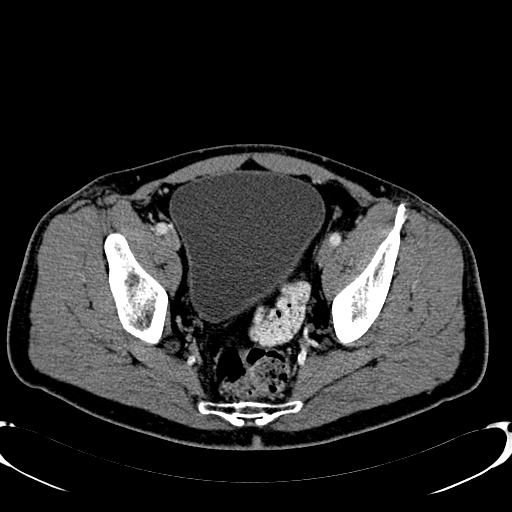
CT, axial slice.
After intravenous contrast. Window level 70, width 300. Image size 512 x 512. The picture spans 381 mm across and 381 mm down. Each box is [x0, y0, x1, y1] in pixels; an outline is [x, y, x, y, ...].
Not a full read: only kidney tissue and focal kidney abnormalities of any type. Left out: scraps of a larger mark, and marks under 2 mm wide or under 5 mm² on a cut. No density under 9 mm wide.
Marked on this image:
This slice is roughly 16 cm below the level of the kidneys and shows no kidney.